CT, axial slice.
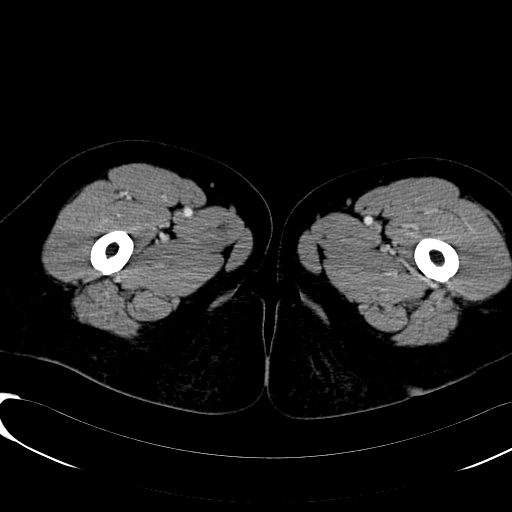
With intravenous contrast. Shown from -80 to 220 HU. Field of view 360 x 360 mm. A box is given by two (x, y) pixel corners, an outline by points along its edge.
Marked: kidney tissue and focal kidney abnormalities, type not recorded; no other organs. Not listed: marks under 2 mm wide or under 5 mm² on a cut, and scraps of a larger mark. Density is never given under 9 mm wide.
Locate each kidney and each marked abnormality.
No kidney is on this slice, which lies roughly 27 cm below the level of the kidneys.